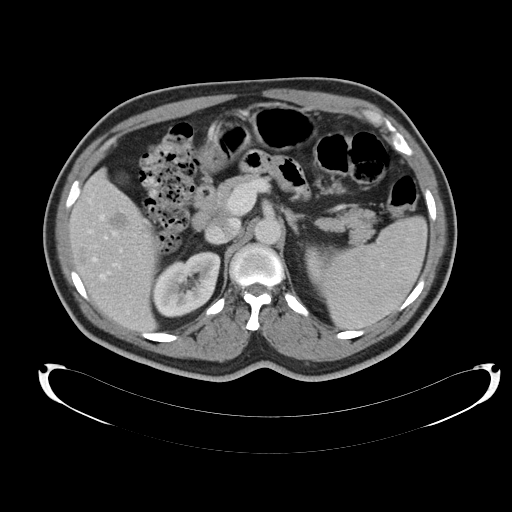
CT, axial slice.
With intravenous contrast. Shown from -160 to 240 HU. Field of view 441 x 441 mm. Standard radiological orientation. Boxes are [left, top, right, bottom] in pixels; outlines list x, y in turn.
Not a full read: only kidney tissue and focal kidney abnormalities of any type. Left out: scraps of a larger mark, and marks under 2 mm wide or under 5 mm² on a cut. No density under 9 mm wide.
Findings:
Right kidney tissue: outline [202, 252, 216, 254, 220, 259, 219, 273, 217, 276, 216, 285, 212, 296, 202, 306, 184, 315, 177, 317, 165, 317, 161, 315, 156, 304, 154, 303, 154, 286, 156, 285, 158, 277, 166, 268, 174, 264, 175, 262, 185, 262, 190, 259, 193, 255]. Left kidney tissue: outline [310, 246, 317, 247, 319, 251, 318, 264, 317, 267, 315, 268, 315, 272, 313, 273, 310, 277, 308, 273, 307, 263, 305, 262, 305, 252, 307, 251, 307, 248], cut through its upper pole.
No focal abnormality is marked in either kidney on this image.